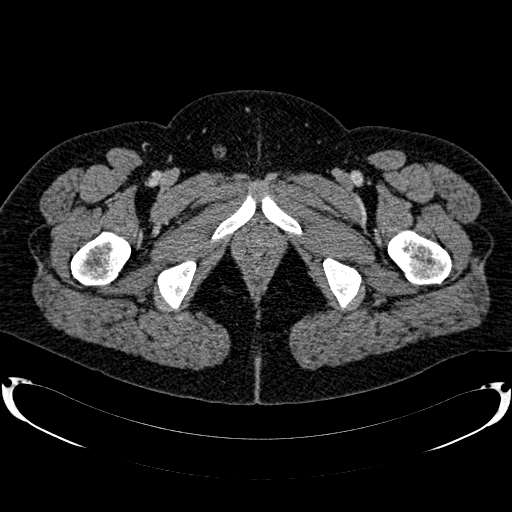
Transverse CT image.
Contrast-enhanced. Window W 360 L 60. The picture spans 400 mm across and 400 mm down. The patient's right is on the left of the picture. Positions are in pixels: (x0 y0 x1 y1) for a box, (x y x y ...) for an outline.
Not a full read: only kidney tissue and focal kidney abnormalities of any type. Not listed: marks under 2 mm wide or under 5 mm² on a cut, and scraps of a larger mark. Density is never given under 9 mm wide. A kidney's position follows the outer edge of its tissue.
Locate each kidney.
No kidney is on this slice, which lies about 23 cm below the level of the kidneys.
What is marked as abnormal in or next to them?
None.